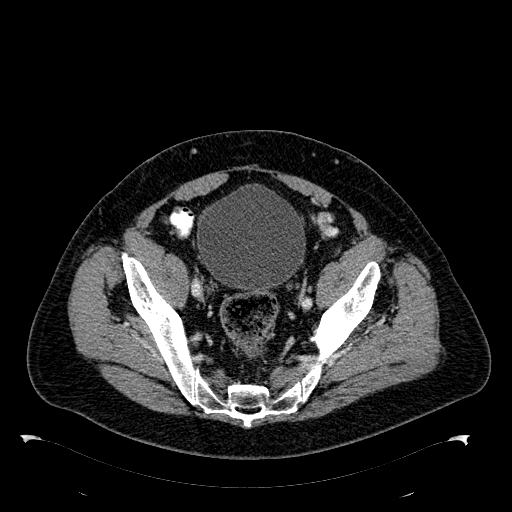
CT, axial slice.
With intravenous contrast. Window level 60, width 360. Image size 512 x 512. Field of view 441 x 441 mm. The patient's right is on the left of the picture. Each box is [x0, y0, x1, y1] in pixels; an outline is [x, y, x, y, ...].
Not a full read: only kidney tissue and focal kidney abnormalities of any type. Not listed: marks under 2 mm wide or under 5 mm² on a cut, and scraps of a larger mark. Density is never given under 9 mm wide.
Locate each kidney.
No kidney is on this slice, which lies about 13 cm below the level of the kidneys.
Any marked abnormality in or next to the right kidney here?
No.
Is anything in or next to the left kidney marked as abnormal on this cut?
No.